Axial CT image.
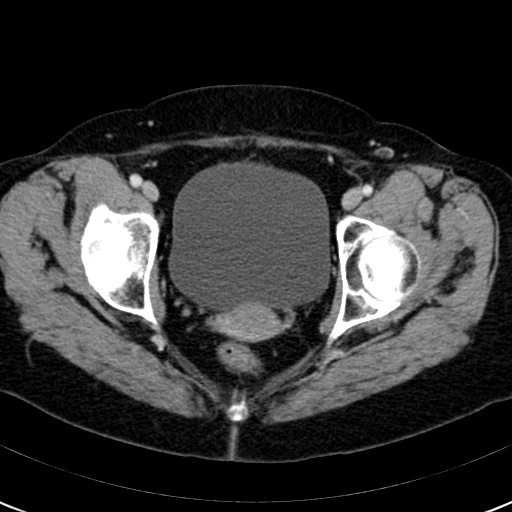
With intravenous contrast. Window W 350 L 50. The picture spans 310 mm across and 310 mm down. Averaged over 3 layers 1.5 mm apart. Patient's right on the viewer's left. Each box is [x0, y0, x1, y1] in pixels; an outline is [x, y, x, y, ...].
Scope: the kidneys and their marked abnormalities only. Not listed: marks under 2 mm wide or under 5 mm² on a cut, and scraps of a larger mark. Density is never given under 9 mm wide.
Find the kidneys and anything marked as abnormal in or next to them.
This slice is roughly 19 cm below the level of the kidneys and shows no kidney.